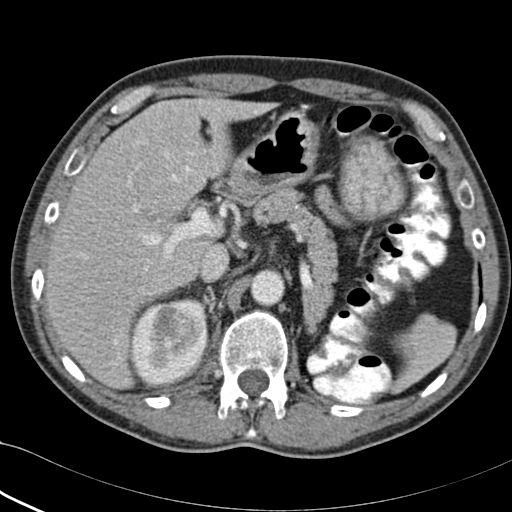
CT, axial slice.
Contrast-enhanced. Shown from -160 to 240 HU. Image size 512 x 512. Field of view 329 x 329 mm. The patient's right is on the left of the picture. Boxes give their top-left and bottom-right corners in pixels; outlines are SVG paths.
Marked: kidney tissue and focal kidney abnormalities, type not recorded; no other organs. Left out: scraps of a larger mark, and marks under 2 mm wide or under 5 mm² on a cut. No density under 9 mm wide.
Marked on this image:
Right kidney tissue: x1=131 y1=298 x2=210 y2=387, cut through its upper pole. The left kidney is not seen on this cut.
Abnormality of the right kidney, anterior part, 14 by 12 mm, at x1=156 y1=306 x2=177 y2=327; attenuation near 40 HU, lower than the kidney tissue beside it (about 105 HU).